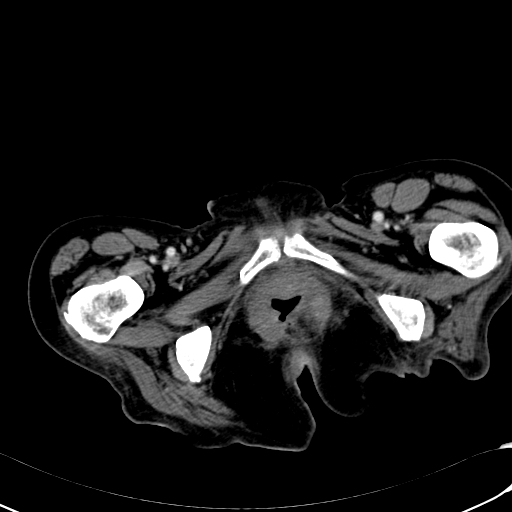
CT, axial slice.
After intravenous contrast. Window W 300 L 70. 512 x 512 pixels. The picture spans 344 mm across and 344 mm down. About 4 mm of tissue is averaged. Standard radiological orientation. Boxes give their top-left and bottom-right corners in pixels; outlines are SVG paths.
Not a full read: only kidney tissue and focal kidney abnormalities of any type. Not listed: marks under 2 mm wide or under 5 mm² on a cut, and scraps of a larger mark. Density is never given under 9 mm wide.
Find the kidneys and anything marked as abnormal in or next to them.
No kidney is on this slice, which lies about 21 cm below the level of the kidneys.